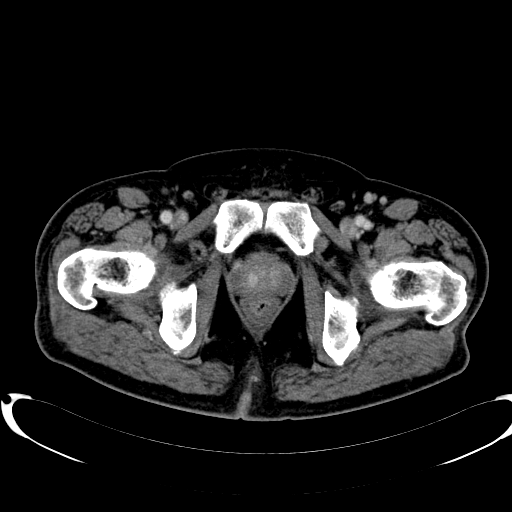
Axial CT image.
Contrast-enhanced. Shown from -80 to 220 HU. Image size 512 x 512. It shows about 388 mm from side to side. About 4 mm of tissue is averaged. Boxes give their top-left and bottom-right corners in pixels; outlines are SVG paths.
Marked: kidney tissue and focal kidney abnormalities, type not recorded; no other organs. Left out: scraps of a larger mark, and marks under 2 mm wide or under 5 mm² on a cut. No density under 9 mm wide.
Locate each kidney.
The slice lies below the level of the kidneys, by roughly 18 cm; no kidney tissue is cut.
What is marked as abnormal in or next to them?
None.